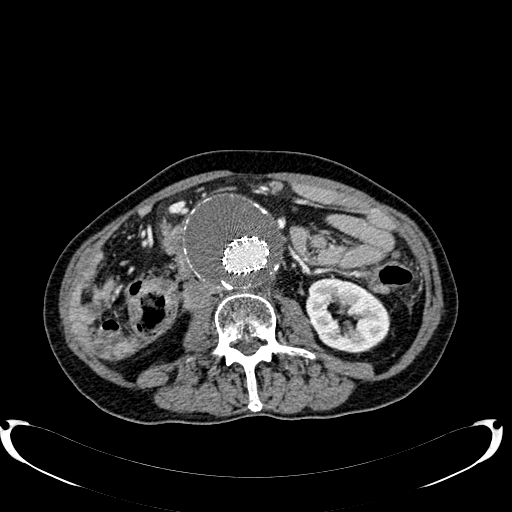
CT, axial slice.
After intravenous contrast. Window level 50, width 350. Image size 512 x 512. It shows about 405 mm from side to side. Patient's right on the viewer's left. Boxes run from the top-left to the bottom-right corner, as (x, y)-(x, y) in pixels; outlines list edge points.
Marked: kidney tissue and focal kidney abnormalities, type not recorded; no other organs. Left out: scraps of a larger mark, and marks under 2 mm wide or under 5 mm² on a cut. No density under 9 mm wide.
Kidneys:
The right kidney is absent. Left kidney tissue: outline (332, 278) (338, 279) (342, 282) (350, 282) (357, 284) (371, 295) (378, 298) (386, 308) (389, 316) (389, 329) (386, 338) (381, 343) (374, 346) (372, 349) (361, 351) (360, 353) (351, 353) (350, 351) (334, 349) (326, 345) (317, 334) (314, 326) (312, 325) (310, 317) (308, 316) (306, 306) (308, 297) (310, 296) (310, 287) (312, 284) (321, 281) (322, 279).
No focal abnormality is marked in the left kidney on this image.